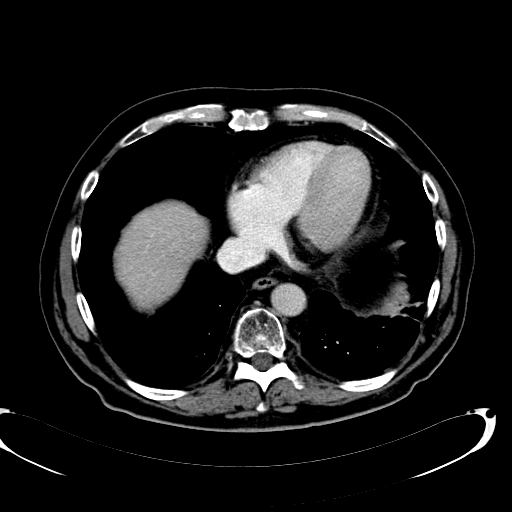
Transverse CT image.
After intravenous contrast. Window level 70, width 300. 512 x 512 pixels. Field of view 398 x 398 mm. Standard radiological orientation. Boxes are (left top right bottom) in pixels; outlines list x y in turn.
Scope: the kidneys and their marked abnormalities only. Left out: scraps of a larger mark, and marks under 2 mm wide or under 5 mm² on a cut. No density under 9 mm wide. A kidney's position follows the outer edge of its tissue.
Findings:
The slice lies above the level of the kidneys, by about 7 cm; no kidney tissue is cut.